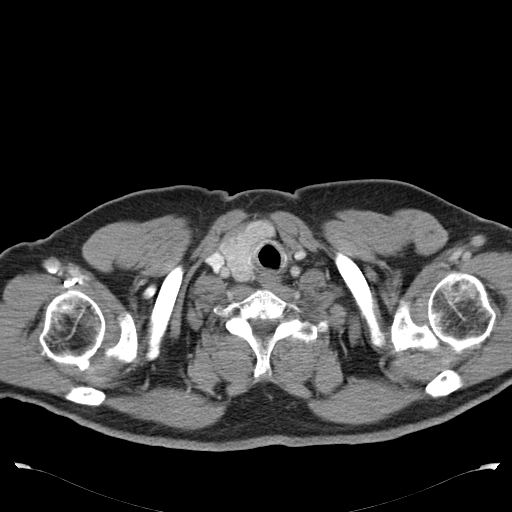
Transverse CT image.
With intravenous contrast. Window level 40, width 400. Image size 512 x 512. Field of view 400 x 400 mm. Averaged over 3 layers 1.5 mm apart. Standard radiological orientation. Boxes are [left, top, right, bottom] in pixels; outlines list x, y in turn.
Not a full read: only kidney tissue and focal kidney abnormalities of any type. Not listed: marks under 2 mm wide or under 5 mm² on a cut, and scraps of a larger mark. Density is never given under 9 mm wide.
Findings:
No kidney is on this slice, which lies about 29 cm above the level of the kidneys.